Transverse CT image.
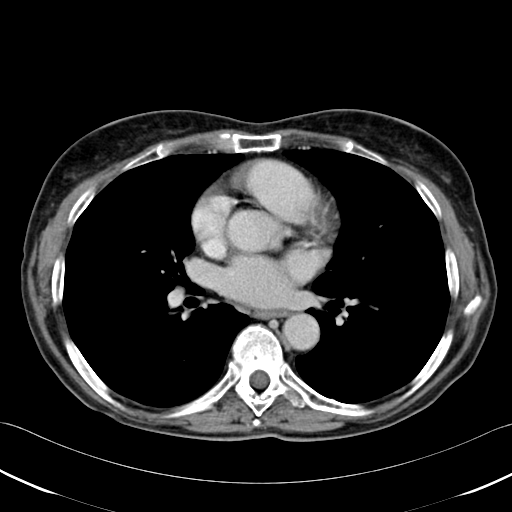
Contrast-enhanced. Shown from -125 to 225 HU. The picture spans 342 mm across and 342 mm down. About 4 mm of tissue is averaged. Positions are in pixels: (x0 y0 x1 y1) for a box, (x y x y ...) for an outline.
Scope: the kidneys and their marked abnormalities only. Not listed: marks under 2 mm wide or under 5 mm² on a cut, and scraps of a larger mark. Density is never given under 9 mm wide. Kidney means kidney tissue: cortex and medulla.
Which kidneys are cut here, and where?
The slice lies above the level of the kidneys, by roughly 13 cm; no kidney tissue is cut.
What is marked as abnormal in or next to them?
None.